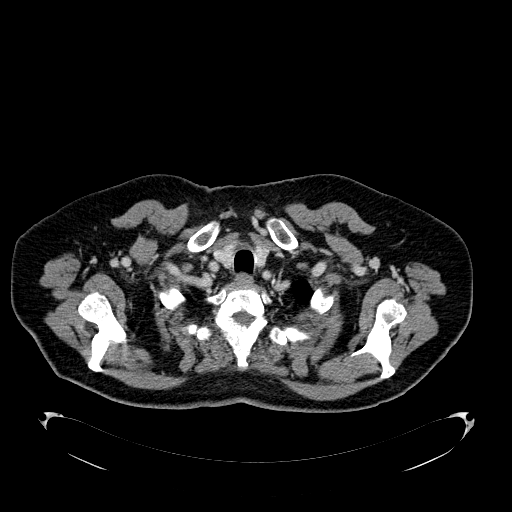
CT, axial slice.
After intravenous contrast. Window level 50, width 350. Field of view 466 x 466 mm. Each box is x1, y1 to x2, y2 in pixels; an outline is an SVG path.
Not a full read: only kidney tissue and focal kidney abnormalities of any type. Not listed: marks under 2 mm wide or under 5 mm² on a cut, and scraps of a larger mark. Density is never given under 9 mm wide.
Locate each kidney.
The slice lies above the level of the kidneys, by roughly 29 cm; no kidney tissue is cut.
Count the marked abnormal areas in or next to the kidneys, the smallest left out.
None.